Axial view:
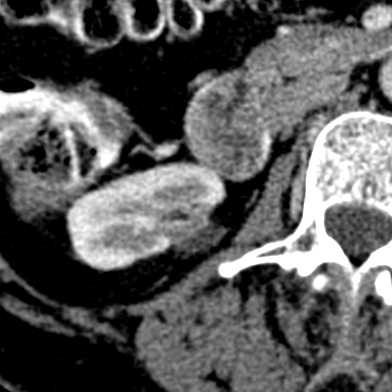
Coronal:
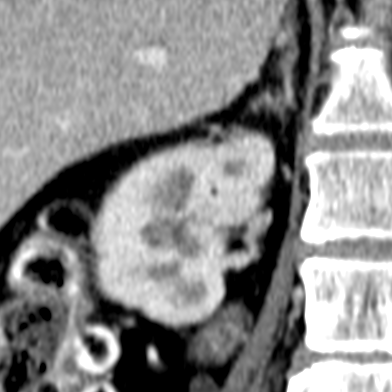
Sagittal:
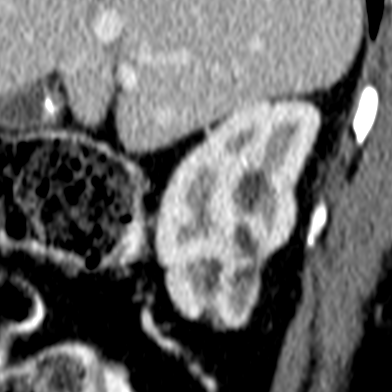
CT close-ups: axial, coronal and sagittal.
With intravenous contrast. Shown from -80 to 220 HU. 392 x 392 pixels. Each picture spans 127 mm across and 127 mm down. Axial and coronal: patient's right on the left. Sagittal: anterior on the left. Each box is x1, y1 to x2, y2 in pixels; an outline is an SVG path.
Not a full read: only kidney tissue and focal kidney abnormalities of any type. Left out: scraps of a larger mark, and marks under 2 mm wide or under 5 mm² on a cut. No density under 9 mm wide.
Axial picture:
Right kidney x1=67 y1=159 x2=227 y2=273, at the level of its lower third.
The right kidney shows no marked focal lesion here.
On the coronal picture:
Right kidney x1=93 y1=129 x2=278 y2=332.
The right kidney shows no marked focal lesion here.
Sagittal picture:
Right kidney x1=154 y1=96 x2=324 y2=333.
No focal abnormality is marked in the right kidney on this image.